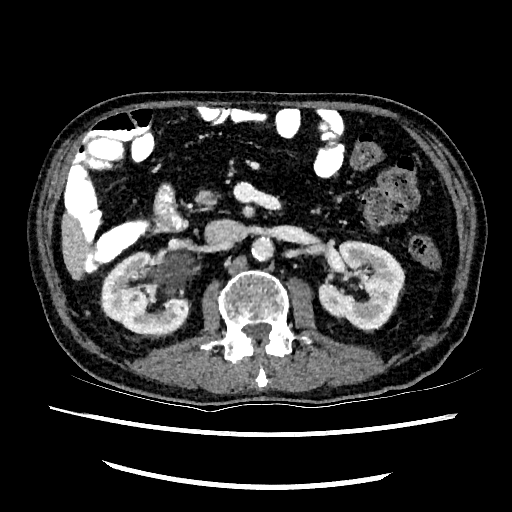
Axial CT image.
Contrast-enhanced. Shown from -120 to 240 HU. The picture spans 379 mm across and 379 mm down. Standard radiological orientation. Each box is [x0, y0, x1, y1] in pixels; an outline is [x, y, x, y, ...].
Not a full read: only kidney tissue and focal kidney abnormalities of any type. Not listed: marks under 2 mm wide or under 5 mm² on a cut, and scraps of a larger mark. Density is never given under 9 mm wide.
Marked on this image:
Right kidney tissue: outline [135, 253, 149, 253, 150, 258, 152, 259, 151, 263, 145, 269, 140, 269, 137, 272, 134, 280, 131, 280, 128, 283, 128, 287, 131, 289, 136, 289, 141, 292, 144, 292, 142, 294, 146, 297, 146, 311, 150, 313, 157, 313, 162, 311, 166, 308, 166, 305, 170, 301, 185, 300, 188, 303, 189, 307, 188, 316, 186, 317, 185, 322, 176, 330, 167, 332, 166, 334, 159, 335, 138, 334, 137, 332, 128, 330, 125, 326, 123, 326, 117, 320, 113, 320, 104, 312, 103, 305, 101, 304, 101, 296, 103, 295, 103, 285, 105, 278, 115, 268, 115, 266, 118, 263], at the level of its interpolar region. Left kidney tissue: outline [349, 240, 370, 243, 371, 245, 381, 247, 383, 250, 388, 251, 400, 263, 401, 268, 404, 270, 404, 285, 403, 289, 400, 291, 396, 307, 390, 314, 389, 319, 380, 328, 377, 328, 376, 330, 362, 330, 361, 328, 354, 326, 345, 317, 332, 315, 329, 311, 327, 311, 322, 304, 322, 301, 320, 300, 319, 289, 320, 286, 323, 284, 334, 285, 344, 295, 354, 297, 354, 299, 358, 303, 364, 303, 369, 298, 365, 289, 363, 288, 363, 284, 373, 275, 372, 268, 367, 266, 359, 267, 358, 269, 351, 269, 343, 262, 342, 258, 340, 257, 339, 246, 342, 243], at the level of its interpolar region.
| Finding | Site and notes | Size | Density | Location |
|---|---|---|---|---|
| focal abnormality, right kidney | - | 0.8 x 0.5 cm | - | [129, 293, 140, 303] |
| focal abnormality, right kidney | smaller than 5 mm in this plane | - | - | [179, 305, 185, 311] |
No focal abnormality is recorded in the left kidney on this cut.